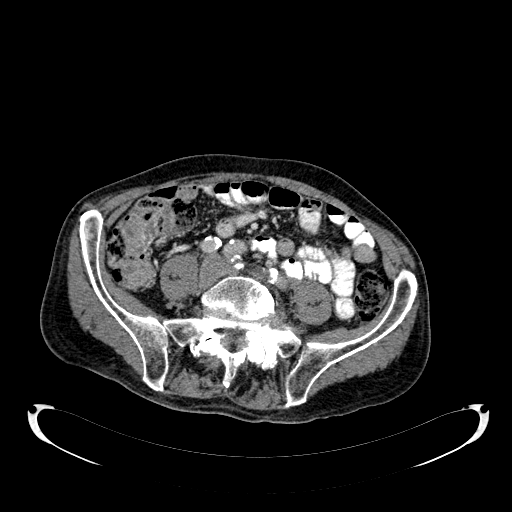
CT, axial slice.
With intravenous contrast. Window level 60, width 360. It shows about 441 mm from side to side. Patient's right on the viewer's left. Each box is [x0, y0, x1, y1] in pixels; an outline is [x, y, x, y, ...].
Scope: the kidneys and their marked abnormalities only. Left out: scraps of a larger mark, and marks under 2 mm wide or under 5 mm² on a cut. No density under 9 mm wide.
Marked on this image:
The slice lies below the level of the kidneys, by less than 3 cm; no kidney tissue is cut.